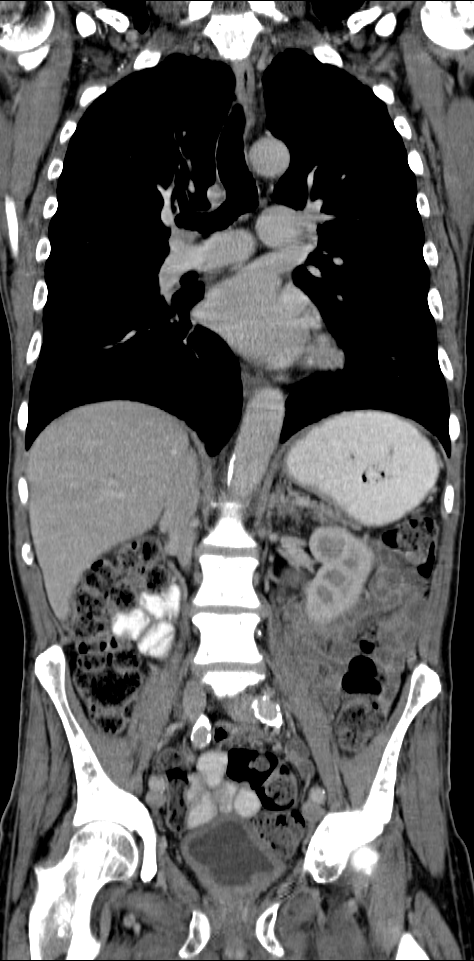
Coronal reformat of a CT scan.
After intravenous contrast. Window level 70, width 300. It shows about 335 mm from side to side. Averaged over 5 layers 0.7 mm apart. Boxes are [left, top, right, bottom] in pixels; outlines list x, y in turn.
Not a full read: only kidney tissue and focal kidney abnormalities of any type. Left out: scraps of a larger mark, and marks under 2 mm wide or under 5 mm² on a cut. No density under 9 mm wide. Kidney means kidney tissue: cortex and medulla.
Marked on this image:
No right kidney on this image. Left kidney [302, 525, 375, 622].